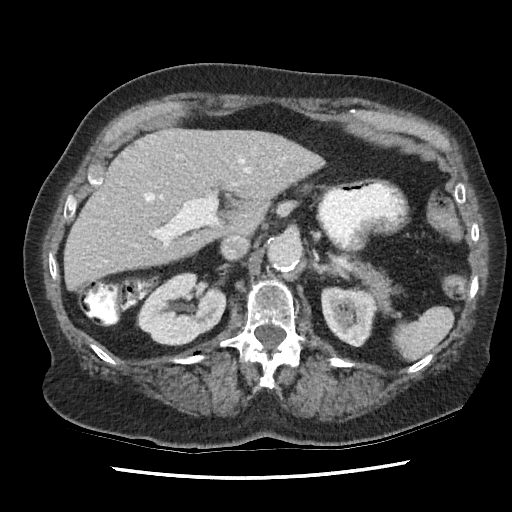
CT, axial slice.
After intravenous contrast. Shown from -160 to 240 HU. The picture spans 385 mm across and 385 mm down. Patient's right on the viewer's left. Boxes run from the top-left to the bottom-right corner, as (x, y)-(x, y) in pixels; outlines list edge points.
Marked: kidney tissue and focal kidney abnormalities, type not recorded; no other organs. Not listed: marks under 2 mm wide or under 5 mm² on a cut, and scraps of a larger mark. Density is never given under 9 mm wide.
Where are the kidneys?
Right kidney tissue: (136, 272)-(228, 347), at the level of its middle third. Left kidney tissue: (320, 285)-(377, 349), at the level of its upper third.
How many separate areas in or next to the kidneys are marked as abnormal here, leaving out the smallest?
None.
No abnormality is recorded in either kidney on this cut.